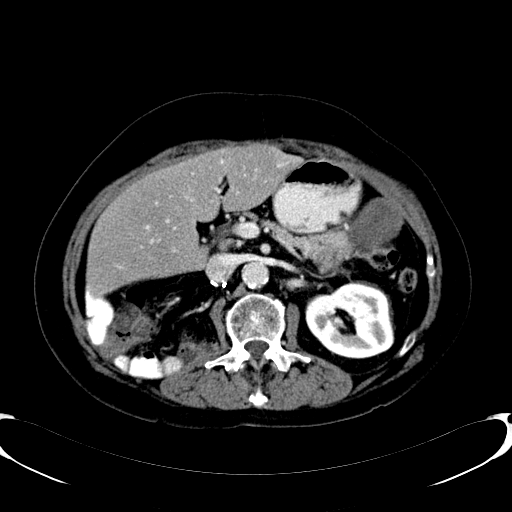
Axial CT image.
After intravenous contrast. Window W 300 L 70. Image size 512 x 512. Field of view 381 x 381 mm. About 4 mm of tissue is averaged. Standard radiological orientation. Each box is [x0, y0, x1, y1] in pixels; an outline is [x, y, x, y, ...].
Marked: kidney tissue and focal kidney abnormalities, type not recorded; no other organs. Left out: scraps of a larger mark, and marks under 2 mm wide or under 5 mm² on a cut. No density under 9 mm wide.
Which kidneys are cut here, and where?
There is no right kidney. Left kidney tissue: outline [348, 284, 371, 286, 372, 288, 378, 289, 381, 292, 383, 292, 384, 295, 387, 297, 388, 313, 390, 314, 392, 331, 394, 332, 394, 343, 387, 351, 379, 353, 375, 356, 364, 358, 337, 355, 336, 353, 329, 351, 310, 331, 306, 321, 306, 310, 308, 309, 310, 301, 317, 296, 327, 296, 328, 294, 334, 293, 341, 286].
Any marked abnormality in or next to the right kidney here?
No.
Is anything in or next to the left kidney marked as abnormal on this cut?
No. No focal abnormality is marked in the left kidney on this image.